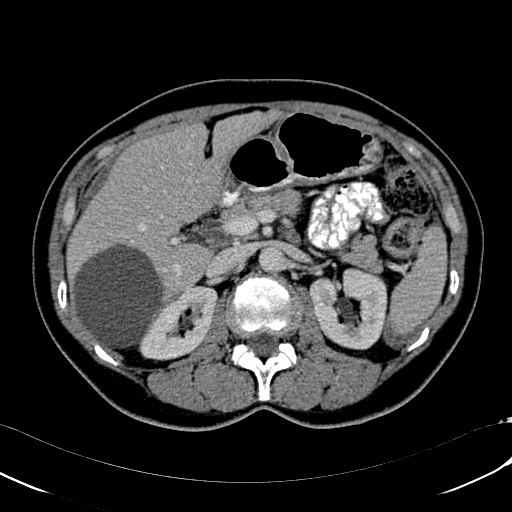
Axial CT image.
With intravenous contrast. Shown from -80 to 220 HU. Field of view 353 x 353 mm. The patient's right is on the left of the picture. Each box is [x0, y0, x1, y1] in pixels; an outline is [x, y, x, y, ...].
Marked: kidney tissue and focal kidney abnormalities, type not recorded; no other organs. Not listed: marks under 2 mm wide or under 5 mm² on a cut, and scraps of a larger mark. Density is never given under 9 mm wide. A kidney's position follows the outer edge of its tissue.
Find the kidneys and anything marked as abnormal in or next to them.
Right kidney tissue: [139, 285, 219, 361]; the slice crosses its upper third. Left kidney tissue: [308, 267, 389, 352].
No focal abnormality is marked in either kidney on this image.